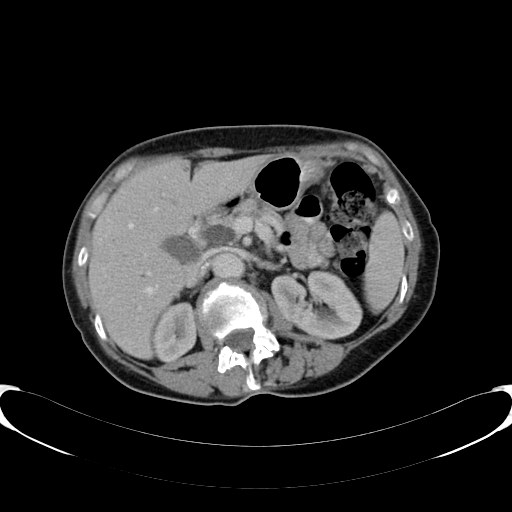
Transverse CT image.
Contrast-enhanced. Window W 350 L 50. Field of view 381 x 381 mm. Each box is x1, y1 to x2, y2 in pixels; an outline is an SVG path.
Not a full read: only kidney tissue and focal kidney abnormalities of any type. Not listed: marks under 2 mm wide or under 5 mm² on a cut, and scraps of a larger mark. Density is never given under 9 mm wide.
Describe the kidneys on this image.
Right kidney tissue: x1=152 y1=301 x2=198 y2=364, cut through its upper third. Left kidney tissue: x1=269 y1=269 x2=364 y2=340.
No abnormality is recorded in either kidney on this cut.